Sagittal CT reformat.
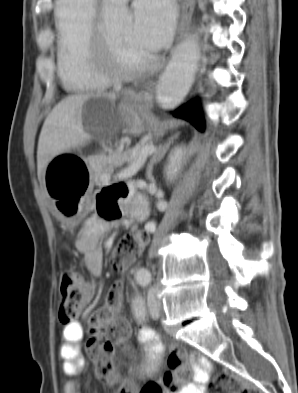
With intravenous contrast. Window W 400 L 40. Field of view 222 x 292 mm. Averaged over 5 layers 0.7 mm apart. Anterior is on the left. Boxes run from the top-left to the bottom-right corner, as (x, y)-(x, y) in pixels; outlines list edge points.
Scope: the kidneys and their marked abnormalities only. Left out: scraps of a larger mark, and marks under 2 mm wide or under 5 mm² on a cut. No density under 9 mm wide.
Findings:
Left kidney tissue: outline (176, 147) (186, 147) (190, 150) (191, 155) (189, 157) (189, 161) (187, 162) (185, 167) (182, 169) (182, 171) (179, 173) (178, 177) (175, 179) (173, 183) (167, 183) (164, 177) (164, 166) (168, 161) (170, 152).
No focal lesion is recorded in the left kidney on this cut.